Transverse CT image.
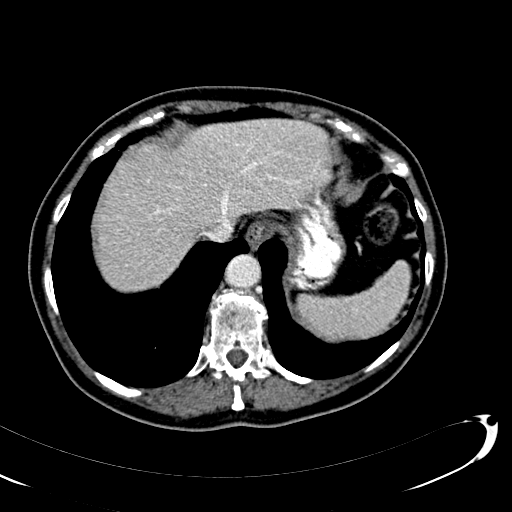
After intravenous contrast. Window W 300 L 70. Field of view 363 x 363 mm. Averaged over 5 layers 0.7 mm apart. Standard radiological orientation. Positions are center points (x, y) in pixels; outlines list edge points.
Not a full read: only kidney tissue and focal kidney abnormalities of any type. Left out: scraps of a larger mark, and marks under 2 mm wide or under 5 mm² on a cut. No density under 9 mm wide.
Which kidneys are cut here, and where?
No kidney is on this slice, which lies roughly 3 cm above the level of the kidneys.
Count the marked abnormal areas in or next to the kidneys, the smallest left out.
None.